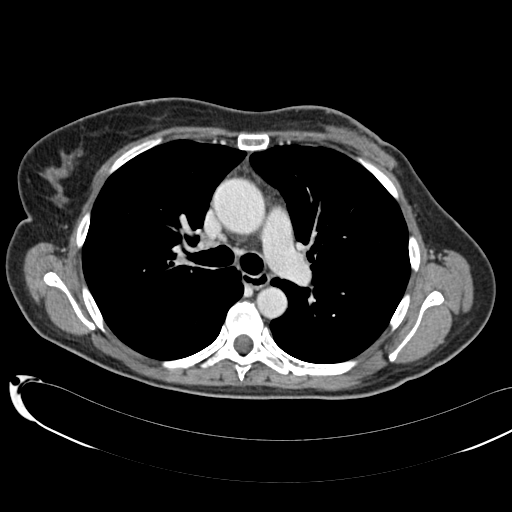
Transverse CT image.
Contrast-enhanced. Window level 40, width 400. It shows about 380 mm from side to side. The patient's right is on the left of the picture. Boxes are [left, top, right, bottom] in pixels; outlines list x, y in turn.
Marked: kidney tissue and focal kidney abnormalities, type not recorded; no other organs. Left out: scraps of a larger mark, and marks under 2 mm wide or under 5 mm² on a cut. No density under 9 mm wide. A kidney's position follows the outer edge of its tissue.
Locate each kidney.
This slice is about 15 cm above the level of the kidneys and shows no kidney.
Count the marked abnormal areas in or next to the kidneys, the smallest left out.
None.